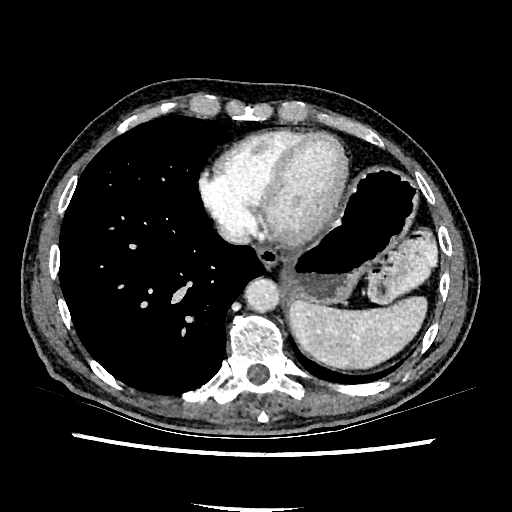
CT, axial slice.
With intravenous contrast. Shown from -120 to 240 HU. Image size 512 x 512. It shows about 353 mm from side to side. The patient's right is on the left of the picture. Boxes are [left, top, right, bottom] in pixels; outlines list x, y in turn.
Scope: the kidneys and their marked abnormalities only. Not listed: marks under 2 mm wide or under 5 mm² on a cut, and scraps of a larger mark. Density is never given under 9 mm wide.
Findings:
The slice lies above the level of the kidneys, by about 4 cm; no kidney tissue is cut.